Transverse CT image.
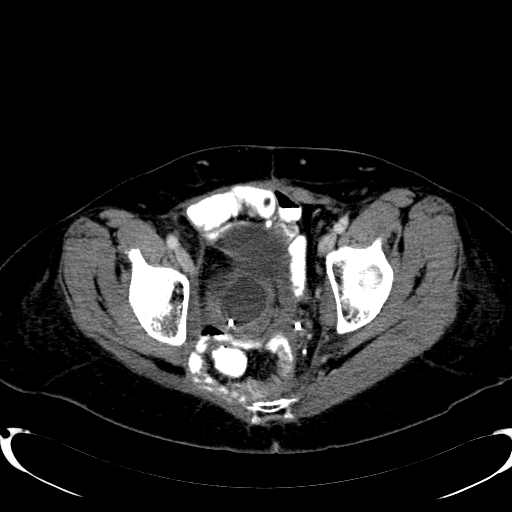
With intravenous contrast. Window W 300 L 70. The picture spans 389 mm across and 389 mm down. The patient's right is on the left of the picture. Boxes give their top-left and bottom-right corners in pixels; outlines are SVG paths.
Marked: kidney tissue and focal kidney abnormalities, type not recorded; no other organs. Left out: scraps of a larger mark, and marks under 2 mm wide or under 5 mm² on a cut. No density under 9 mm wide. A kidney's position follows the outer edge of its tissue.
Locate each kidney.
No kidney is on this slice, which lies roughly 15 cm below the level of the kidneys.
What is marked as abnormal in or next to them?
None.